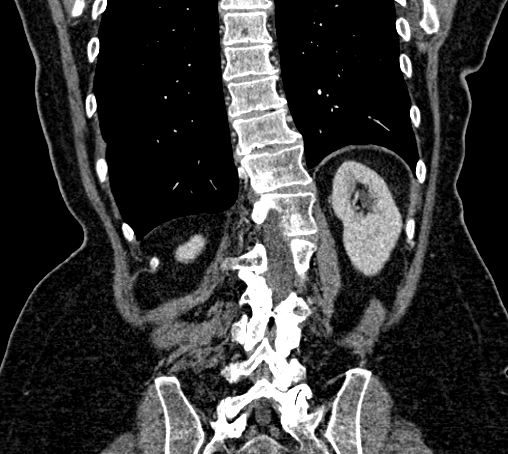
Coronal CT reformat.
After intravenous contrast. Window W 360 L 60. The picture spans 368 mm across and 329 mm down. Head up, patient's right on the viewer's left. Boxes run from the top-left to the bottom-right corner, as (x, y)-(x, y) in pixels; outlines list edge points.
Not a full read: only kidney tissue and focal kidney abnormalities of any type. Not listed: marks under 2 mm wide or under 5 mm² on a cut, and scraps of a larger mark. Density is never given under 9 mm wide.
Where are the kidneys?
The right renal parenchyma is at (173, 234)-(209, 265). The left renal parenchyma is at (330, 158)-(405, 277).
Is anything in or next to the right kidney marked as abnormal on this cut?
No. The right kidney shows no marked lesion here.
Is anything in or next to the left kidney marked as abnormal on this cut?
No. No lesion is recorded in the left kidney on this cut.